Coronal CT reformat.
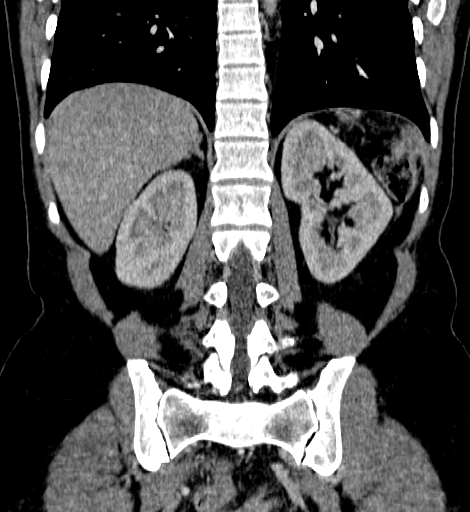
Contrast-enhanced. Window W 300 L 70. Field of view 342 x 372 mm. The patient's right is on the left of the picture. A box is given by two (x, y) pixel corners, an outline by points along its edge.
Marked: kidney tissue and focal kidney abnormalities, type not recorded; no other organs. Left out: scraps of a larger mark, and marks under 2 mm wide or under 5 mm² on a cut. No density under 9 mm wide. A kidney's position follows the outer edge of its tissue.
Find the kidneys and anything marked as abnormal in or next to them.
Right kidney tissue: (113, 167)-(200, 291). The left renal parenchyma is at (279, 118)-(395, 287).
No abnormality is recorded in either kidney on this cut.